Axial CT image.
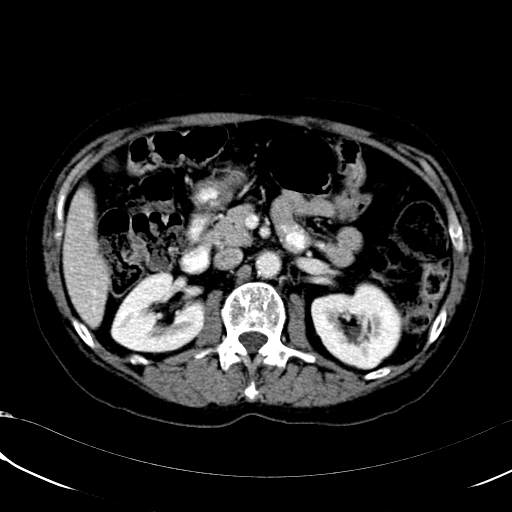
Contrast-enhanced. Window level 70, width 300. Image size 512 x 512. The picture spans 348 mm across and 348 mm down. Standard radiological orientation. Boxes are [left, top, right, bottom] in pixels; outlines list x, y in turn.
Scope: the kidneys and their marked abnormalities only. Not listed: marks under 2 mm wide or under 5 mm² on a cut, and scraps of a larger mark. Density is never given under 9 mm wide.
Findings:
Right kidney tissue: outline [160, 273, 168, 273, 171, 275, 173, 279, 171, 295, 164, 301, 154, 302, 150, 304, 144, 311, 147, 314, 159, 315, 160, 316, 158, 322, 163, 327, 169, 327, 173, 324, 175, 318, 181, 311, 191, 307, 199, 302, 204, 307, 203, 327, 200, 334, 191, 343, 173, 351, 143, 352, 132, 350, 122, 346, 116, 342, 111, 335, 111, 326, 122, 301, 132, 290, 147, 277], cut through its mid portion. Left kidney tissue: outline [362, 284, 373, 284, 383, 290, 392, 301, 400, 319, 399, 340, 391, 354, 385, 358, 377, 367, 366, 370, 361, 370, 358, 367, 353, 366, 353, 364, 345, 363, 336, 357, 328, 349, 323, 340, 320, 338, 319, 334, 318, 337, 314, 321, 311, 315, 311, 306, 315, 298, 330, 295, 346, 295, 349, 297, 352, 297, 355, 294, 356, 288].
No focal abnormality is marked in either kidney on this image.